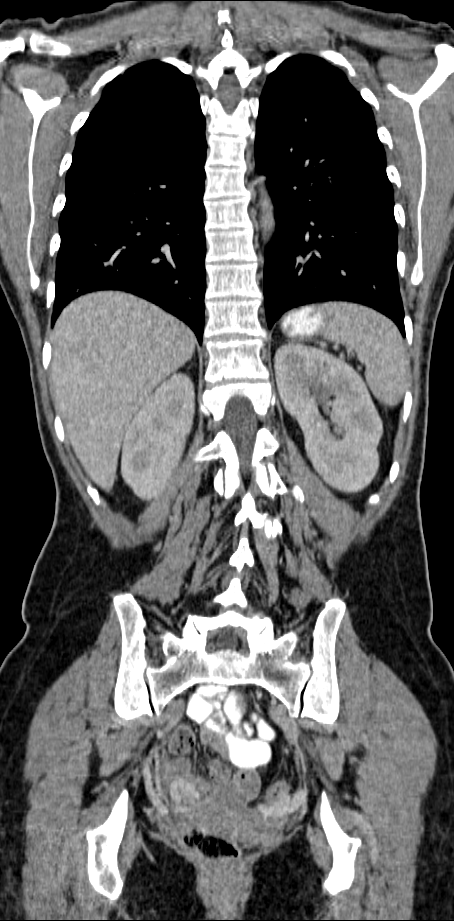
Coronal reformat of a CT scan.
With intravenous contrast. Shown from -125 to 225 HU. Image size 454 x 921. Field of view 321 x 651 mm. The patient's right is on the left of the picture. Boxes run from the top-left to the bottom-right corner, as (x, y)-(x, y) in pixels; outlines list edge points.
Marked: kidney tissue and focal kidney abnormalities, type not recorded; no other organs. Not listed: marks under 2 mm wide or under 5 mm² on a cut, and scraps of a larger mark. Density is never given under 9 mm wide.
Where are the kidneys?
Right kidney tissue: outline (177, 373) (182, 374) (191, 382) (193, 386) (194, 395) (191, 426) (186, 438) (186, 452) (180, 465) (171, 478) (170, 487) (161, 494) (155, 500) (154, 503) (148, 503) (144, 497) (136, 494) (132, 487) (126, 482) (121, 475) (121, 460) (124, 445) (124, 437) (130, 424) (140, 410) (156, 394) (159, 388). Left kidney tissue: outline (280, 346) (308, 346) (310, 348) (318, 348) (319, 350) (323, 350) (349, 365) (364, 380) (369, 395) (381, 418) (383, 424) (383, 434) (379, 439) (376, 450) (379, 458) (379, 468) (376, 472) (376, 475) (372, 478) (372, 481) (361, 492) (358, 492) (356, 494) (345, 494) (339, 490) (336, 490) (321, 475) (319, 475) (317, 470) (314, 468) (304, 447) (304, 436) (301, 427) (296, 419) (289, 414) (277, 389) (277, 379) (274, 369) (274, 359).
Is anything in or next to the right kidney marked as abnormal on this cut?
No. No focal abnormality is recorded in the right kidney on this cut.
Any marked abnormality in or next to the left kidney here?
No. The left kidney shows no marked focal abnormality here.